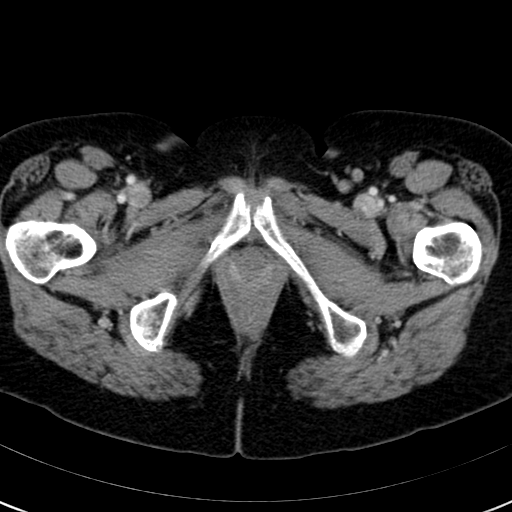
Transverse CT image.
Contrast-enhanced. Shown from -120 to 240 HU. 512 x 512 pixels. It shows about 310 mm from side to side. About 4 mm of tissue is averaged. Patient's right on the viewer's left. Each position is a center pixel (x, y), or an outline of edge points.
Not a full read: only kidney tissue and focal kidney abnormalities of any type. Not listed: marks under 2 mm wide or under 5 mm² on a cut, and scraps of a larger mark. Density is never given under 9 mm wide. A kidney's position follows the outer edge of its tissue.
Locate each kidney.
No kidney is on this slice, which lies about 24 cm below the level of the kidneys.
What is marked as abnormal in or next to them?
None.